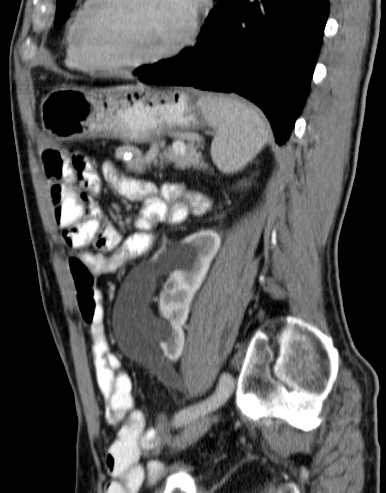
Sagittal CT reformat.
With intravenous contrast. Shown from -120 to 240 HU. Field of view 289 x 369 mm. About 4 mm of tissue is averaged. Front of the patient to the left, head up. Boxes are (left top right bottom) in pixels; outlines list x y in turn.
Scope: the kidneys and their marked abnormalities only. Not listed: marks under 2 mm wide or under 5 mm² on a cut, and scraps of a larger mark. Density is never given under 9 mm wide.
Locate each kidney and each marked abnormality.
The left renal parenchyma is at (158 227 222 363).
The left kidney shows no marked focal abnormality here.